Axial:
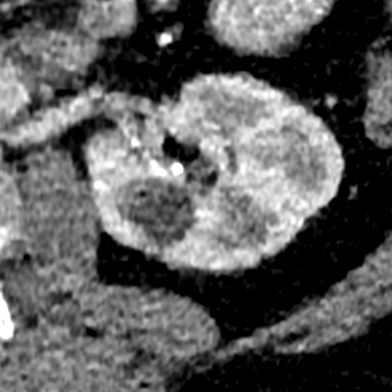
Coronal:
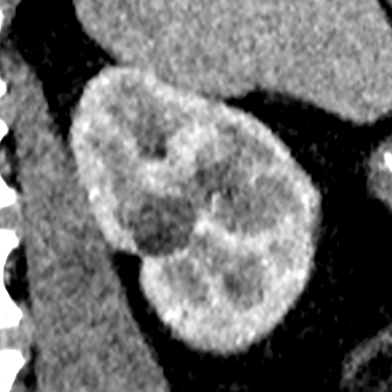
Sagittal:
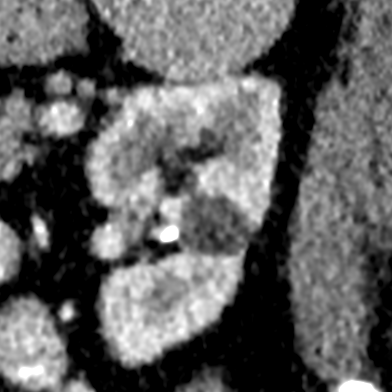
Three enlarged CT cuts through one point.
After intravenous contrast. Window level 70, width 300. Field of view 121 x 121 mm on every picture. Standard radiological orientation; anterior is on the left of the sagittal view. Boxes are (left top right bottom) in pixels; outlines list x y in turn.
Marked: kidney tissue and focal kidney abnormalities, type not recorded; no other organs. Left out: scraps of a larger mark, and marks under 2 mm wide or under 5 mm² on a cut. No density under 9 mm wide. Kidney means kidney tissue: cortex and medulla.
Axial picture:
Left kidney tissue: outline (219 73 242 75 254 81 265 83 286 97 293 98 300 105 322 119 341 146 344 159 344 178 339 193 333 197 330 205 297 239 289 243 281 253 271 256 262 264 249 269 237 269 230 272 206 272 200 269 191 269 173 264 158 255 133 247 110 233 101 214 94 175 91 171 89 149 92 141 102 135 112 133 114 135 121 135 131 141 134 151 141 161 149 167 169 175 169 179 172 181 171 186 156 184 149 189 141 190 137 194 137 204 131 206 129 209 130 217 160 246 181 239 192 223 192 204 190 196 183 189 175 187 174 182 198 181 199 185 204 189 213 188 219 191 225 191 230 186 237 172 236 158 233 154 227 149 207 145 188 122 181 107 183 94 189 82), at the level of its mid portion.
Lesion of the left kidney, posteromedial part, 20 mm, outline (154 184 184 189 190 195 193 207 191 213 192 224 182 239 164 246 159 246 153 242 146 235 145 231 132 221 129 212 130 206 135 205 138 201 136 194 140 190 147 189); about 15 HU inside, close to water in density, lower than the kidney tissue beside it (about 140 HU).
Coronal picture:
Left kidney tissue: outline (116 67 147 72 165 83 176 86 195 96 205 97 255 116 269 126 280 138 283 145 293 154 301 169 311 178 317 191 321 204 321 222 317 232 314 273 308 288 276 330 266 335 261 342 254 344 241 353 213 353 207 349 187 343 160 318 157 310 144 292 141 257 143 255 167 255 188 241 194 213 193 206 189 201 181 198 149 199 139 214 130 222 130 226 135 233 137 242 137 254 116 249 107 238 99 221 79 172 75 155 71 148 71 138 78 108 90 80 105 69).
Lesion of the left kidney, medial mid portion, 22 mm, outline (150 198 185 198 194 207 194 219 188 243 166 256 146 256 141 254 137 249 135 236 129 225 130 220 138 214 145 201).
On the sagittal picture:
Left kidney tissue: outline (240 74 258 75 271 81 282 96 280 109 280 153 278 166 273 175 272 191 267 212 263 220 252 231 225 200 208 198 199 193 192 196 186 216 184 238 196 250 209 255 226 256 237 250 242 250 241 271 236 290 230 301 222 309 219 317 204 330 194 334 187 341 167 350 156 359 145 363 126 363 115 354 113 347 104 333 101 317 104 285 120 269 145 264 157 264 176 254 178 251 179 236 175 228 168 221 169 212 174 204 190 193 197 167 211 159 217 153 218 150 213 146 193 138 183 143 174 143 164 147 157 156 157 198 154 204 106 204 101 202 92 186 91 168 94 150 106 129 133 95 155 86 199 85).
- 22 mm lesion of the left kidney, mid portion, outline (196 193 202 193 210 198 225 199 240 214 250 229 248 241 242 249 229 256 211 256 196 251 186 243 184 239 186 214 192 197).
Axial (127 182 195 248), coronal (127 196 196 258) and sagittal (182 191 252 258) show the same lesion: left kidney, posteromedial mid portion, 20 x 20 x 19 mm (transverse x AP x craniocaudal).